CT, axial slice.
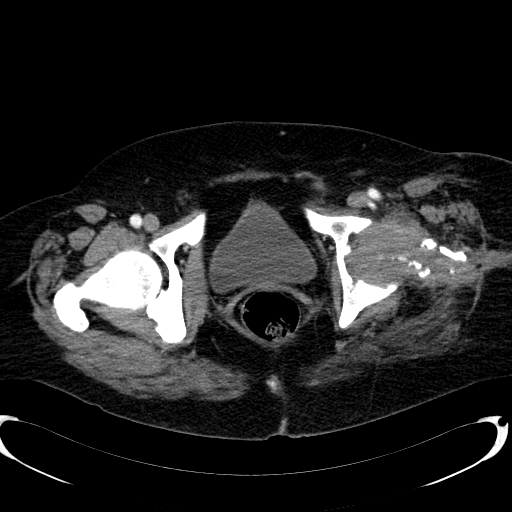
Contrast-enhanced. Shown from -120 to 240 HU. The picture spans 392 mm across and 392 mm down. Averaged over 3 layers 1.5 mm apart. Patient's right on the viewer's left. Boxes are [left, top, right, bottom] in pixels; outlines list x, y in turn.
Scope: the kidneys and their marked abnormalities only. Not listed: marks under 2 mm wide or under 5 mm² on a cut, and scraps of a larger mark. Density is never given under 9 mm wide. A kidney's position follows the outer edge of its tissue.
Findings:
The slice lies below the level of the kidneys, by roughly 20 cm; no kidney tissue is cut.